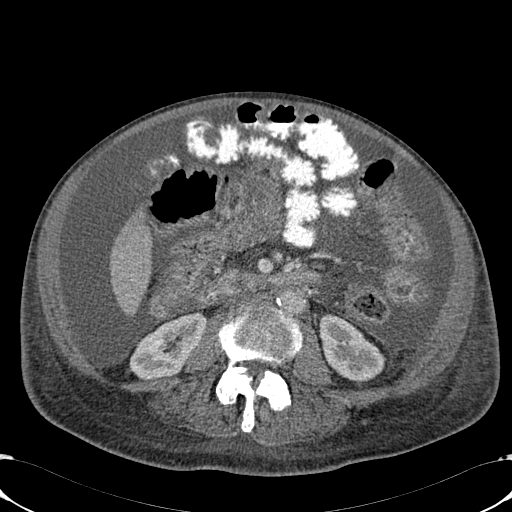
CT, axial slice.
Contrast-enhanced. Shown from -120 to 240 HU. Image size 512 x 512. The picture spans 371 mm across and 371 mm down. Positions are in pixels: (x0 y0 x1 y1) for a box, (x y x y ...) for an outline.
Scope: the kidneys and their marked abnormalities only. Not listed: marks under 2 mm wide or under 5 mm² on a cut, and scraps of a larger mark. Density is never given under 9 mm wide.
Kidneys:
Right kidney (129 311 209 382). Left kidney (319 312 385 382), at the level of its lower third.
No focal abnormality is marked in either kidney on this image.